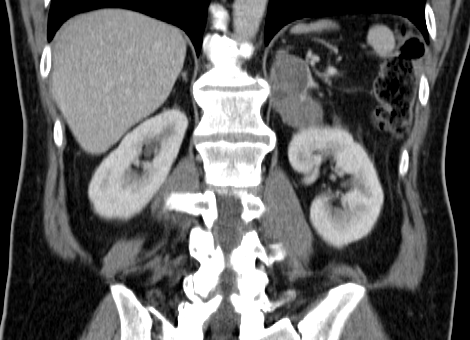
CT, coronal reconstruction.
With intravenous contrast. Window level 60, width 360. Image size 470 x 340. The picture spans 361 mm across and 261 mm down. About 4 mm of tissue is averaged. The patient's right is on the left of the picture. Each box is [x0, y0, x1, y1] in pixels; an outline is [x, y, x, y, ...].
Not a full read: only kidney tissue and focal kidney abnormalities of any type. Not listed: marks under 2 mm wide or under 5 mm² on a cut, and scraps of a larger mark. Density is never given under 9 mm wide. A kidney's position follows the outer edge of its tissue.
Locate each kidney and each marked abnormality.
Right kidney tissue: [86, 104, 190, 221]. Left kidney [286, 125, 385, 249].
No focal lesion is recorded in either kidney on this cut.